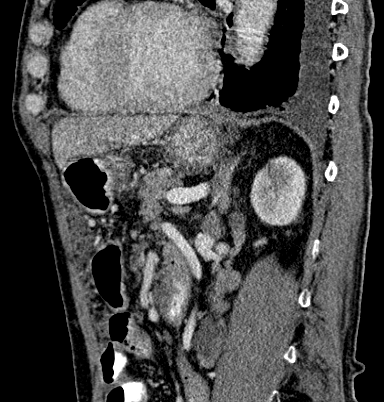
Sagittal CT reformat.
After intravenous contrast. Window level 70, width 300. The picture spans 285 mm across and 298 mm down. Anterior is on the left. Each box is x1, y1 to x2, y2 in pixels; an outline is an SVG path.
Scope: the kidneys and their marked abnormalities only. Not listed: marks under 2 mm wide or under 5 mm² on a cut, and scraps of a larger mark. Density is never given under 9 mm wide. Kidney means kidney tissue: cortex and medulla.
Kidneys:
Left kidney x1=249 y1=155 x2=308 y2=228.
| Finding | Site and notes | Size | Density | Location |
|---|---|---|---|---|
| lesion, left kidney | seen only at its margin on this cut | - | - | x1=272 y1=178 x2=283 y2=182 |